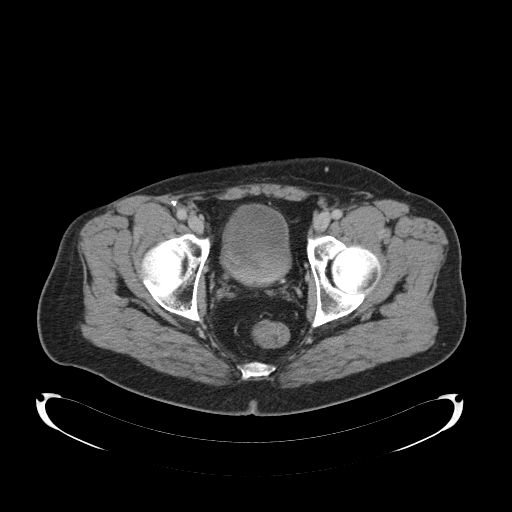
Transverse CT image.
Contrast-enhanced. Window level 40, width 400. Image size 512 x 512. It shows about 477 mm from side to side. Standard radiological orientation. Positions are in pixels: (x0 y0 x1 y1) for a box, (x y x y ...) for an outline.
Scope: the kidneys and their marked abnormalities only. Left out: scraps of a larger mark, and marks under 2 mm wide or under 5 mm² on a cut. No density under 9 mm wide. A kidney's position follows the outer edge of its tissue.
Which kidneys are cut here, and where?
The slice lies below the level of the kidneys, by roughly 19 cm; no kidney tissue is cut.
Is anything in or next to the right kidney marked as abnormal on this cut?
No.
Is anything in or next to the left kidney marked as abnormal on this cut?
No.